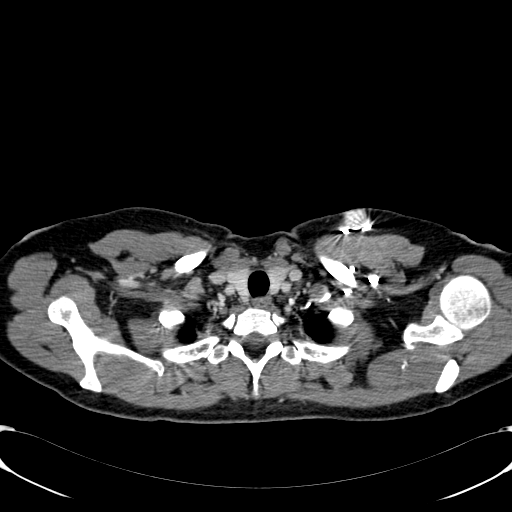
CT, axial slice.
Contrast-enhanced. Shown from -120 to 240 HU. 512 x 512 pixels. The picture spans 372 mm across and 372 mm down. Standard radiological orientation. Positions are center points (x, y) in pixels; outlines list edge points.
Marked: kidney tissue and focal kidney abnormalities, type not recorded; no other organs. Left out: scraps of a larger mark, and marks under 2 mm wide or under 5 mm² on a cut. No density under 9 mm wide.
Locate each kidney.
This slice is roughly 21 cm above the level of the kidneys and shows no kidney.
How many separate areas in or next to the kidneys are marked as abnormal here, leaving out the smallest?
None.